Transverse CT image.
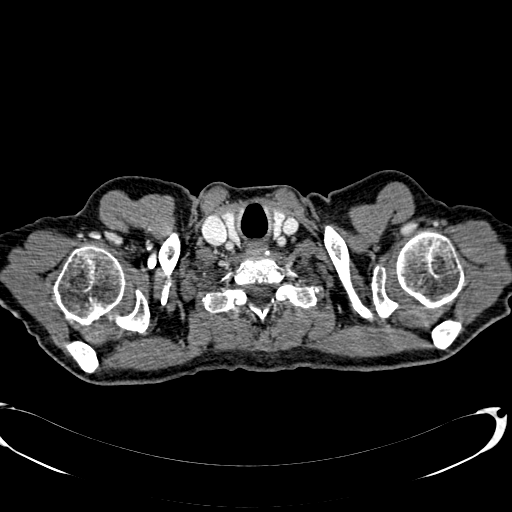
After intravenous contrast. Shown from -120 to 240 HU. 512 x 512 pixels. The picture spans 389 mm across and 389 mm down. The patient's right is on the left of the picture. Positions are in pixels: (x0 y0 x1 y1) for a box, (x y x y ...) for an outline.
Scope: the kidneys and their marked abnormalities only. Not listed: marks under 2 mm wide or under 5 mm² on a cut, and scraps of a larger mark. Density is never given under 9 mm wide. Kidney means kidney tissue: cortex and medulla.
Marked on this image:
No kidney is on this slice, which lies about 29 cm above the level of the kidney.